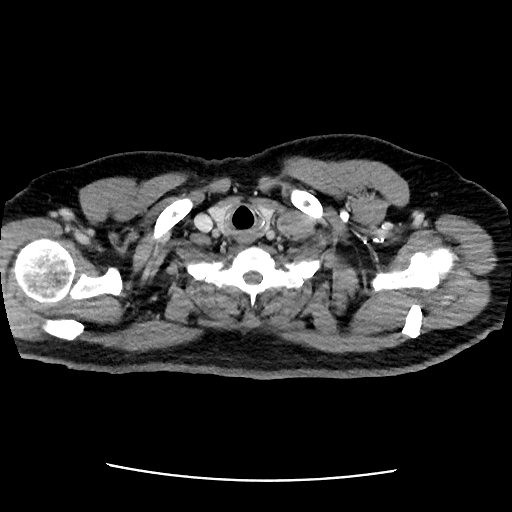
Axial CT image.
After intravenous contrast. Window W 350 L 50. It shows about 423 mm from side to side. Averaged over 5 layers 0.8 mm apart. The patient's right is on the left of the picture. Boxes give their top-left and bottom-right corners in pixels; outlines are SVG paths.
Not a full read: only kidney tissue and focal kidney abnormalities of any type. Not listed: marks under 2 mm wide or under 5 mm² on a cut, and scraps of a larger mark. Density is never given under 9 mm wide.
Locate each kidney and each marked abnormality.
No kidney is on this slice, which lies about 28 cm above the level of the kidneys.